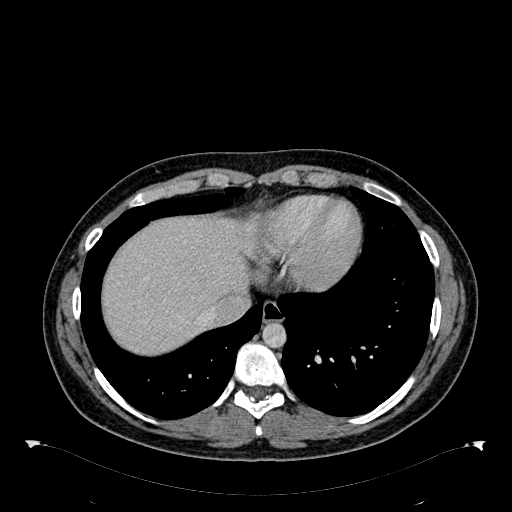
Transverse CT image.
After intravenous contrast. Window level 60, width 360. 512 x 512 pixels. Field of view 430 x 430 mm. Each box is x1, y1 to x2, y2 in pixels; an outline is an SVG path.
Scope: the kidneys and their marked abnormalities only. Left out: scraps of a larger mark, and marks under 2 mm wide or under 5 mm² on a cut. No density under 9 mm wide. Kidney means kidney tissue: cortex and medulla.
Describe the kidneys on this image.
This slice is about 7 cm above the level of the kidneys and shows no kidney.